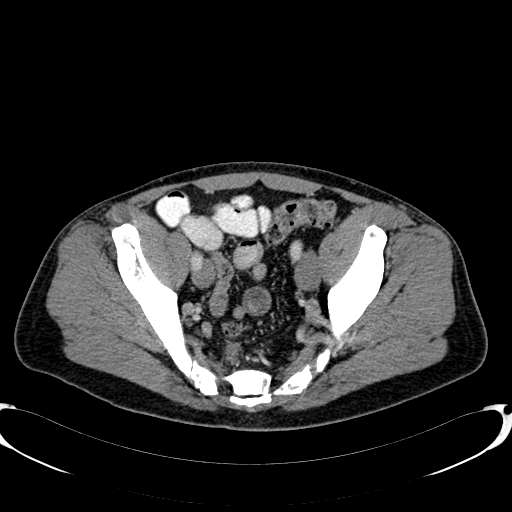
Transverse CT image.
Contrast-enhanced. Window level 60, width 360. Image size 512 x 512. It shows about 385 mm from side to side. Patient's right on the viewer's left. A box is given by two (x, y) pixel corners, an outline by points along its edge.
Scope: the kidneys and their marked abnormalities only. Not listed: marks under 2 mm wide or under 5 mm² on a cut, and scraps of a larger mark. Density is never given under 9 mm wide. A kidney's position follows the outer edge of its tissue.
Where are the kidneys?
The slice lies below the level of the kidneys, by about 11 cm; no kidney tissue is cut.
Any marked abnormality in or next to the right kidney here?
No.
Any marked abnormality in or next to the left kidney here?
No.